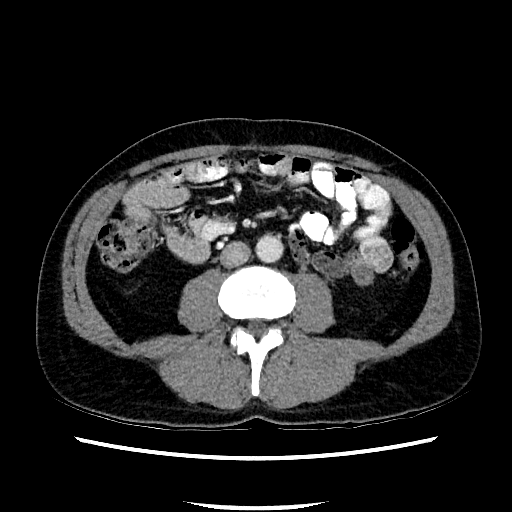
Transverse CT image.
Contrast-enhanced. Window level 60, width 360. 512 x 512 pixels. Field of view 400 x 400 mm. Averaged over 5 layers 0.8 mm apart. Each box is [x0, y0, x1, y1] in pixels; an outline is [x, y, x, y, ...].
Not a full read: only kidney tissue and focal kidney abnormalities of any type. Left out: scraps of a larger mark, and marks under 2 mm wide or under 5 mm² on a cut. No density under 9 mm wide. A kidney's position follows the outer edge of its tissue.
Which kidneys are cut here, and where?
This slice is less than 3 cm below the level of the kidneys and shows no kidney.
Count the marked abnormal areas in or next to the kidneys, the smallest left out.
None.